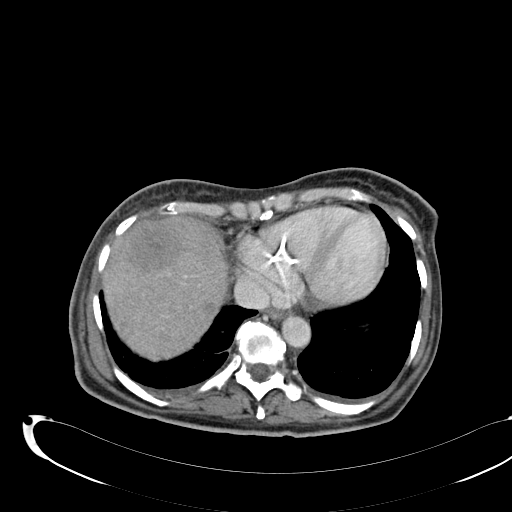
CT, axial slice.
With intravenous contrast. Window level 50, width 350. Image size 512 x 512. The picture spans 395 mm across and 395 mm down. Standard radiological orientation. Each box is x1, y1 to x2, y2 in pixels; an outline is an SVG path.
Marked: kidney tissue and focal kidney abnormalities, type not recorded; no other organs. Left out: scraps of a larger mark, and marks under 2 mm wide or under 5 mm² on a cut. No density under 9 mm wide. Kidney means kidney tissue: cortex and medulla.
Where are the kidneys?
The slice lies above the level of the kidneys, by about 4 cm; no kidney tissue is cut.
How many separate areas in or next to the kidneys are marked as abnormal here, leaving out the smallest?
None.